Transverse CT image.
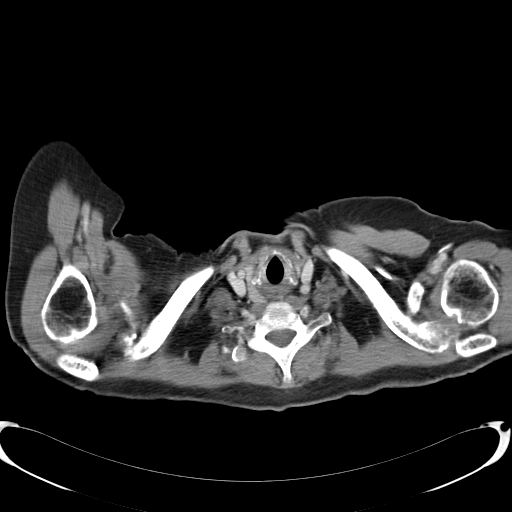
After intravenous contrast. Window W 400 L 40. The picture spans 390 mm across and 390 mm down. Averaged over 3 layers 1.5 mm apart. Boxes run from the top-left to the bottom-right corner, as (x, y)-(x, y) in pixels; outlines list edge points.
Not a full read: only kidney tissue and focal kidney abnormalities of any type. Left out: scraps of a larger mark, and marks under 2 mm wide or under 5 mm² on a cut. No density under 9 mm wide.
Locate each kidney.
The slice lies above the level of the kidney, by roughly 27 cm; no kidney tissue is cut.
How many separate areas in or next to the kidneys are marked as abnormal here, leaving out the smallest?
None.